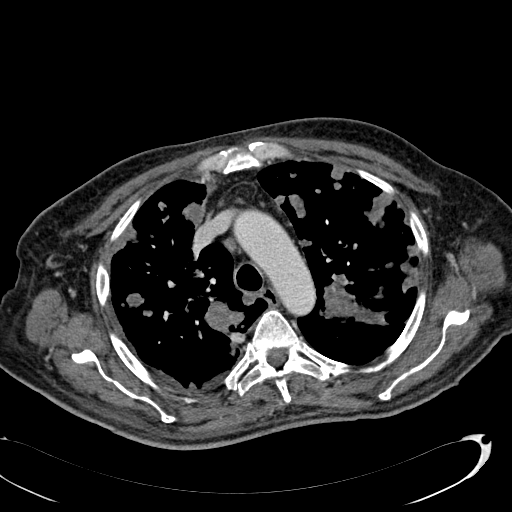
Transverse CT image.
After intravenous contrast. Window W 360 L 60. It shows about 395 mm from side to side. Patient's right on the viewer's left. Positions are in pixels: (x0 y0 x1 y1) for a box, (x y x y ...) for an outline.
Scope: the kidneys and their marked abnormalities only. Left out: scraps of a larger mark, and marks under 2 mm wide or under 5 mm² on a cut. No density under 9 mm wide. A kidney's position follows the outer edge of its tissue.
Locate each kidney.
No kidney is on this slice, which lies about 18 cm above the level of the kidneys.
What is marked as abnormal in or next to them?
None.